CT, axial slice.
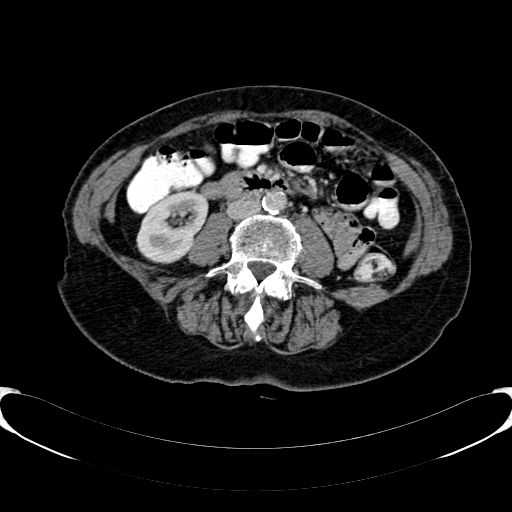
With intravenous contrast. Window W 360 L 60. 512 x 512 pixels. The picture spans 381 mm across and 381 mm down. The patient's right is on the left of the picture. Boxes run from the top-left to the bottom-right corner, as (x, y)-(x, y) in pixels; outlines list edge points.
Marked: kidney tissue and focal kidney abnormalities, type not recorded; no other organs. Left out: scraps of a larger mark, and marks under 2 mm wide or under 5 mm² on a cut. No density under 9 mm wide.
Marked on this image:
The right renal parenchyma is at (136, 190)-(210, 265). No left kidney on this image.
The right kidney shows no marked focal lesion here.